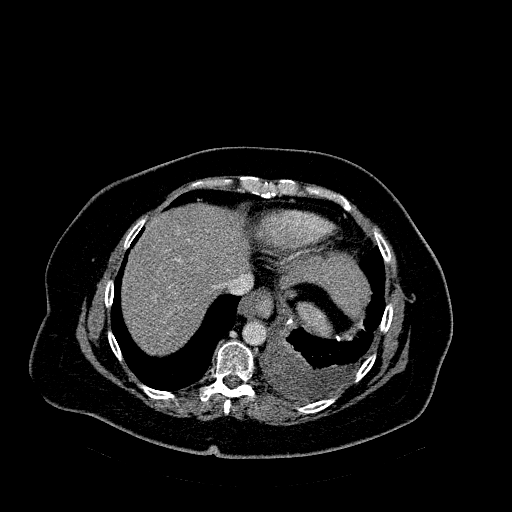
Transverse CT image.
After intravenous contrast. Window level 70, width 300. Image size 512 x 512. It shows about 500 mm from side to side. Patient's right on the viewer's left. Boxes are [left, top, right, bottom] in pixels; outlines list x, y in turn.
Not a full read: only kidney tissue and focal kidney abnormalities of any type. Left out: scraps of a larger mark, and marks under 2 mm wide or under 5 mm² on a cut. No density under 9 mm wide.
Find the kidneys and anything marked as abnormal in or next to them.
The slice lies above the level of the kidneys, by about 7 cm; no kidney tissue is cut.